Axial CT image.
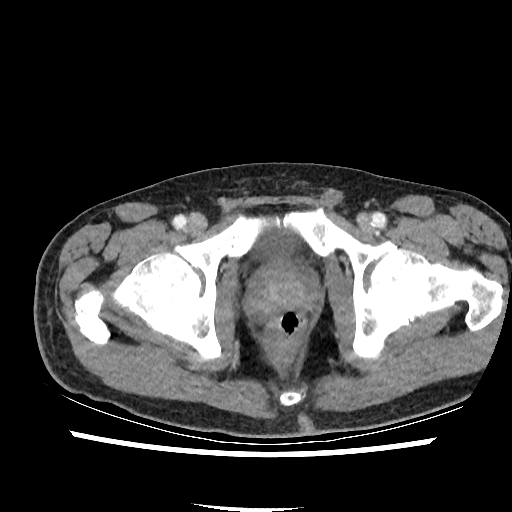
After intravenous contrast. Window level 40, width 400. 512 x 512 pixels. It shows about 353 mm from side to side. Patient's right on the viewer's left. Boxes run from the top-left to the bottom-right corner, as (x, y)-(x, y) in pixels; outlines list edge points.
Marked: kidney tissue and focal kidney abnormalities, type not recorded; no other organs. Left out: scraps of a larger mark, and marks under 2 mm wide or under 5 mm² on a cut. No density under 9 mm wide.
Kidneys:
No kidney is on this slice, which lies roughly 19 cm below the level of the kidneys.